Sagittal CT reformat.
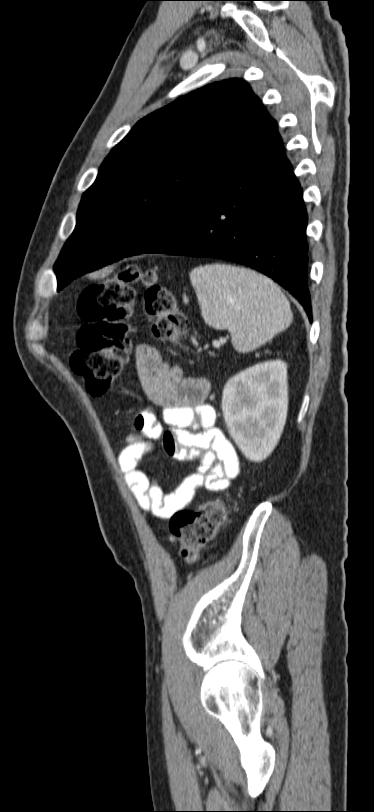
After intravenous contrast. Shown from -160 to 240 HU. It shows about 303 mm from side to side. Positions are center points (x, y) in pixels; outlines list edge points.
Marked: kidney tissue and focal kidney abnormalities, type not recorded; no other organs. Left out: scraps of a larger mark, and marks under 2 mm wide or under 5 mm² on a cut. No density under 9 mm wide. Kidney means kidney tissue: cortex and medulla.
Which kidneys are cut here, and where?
Left kidney tissue: outline (266, 361) (283, 361) (287, 365) (287, 418) (280, 440) (276, 447) (273, 449) (271, 455) (267, 459) (264, 459) (261, 463) (252, 463) (249, 459) (246, 459) (240, 452) (238, 446) (230, 437) (230, 434) (226, 429) (222, 411) (223, 390) (226, 383) (236, 374) (239, 372) (243, 372) (247, 368) (259, 365).
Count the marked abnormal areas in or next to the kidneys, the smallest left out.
None.
The left kidney shows no marked abnormality here.